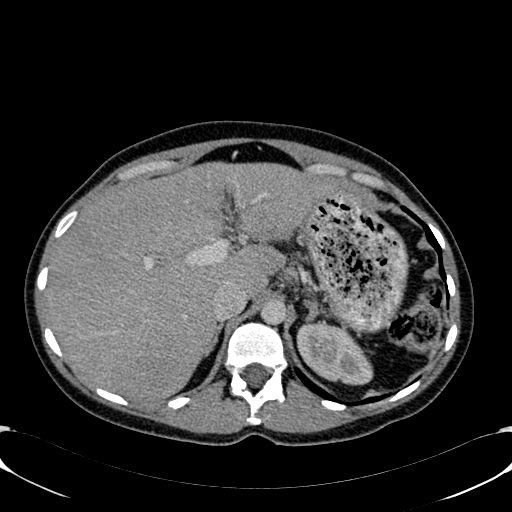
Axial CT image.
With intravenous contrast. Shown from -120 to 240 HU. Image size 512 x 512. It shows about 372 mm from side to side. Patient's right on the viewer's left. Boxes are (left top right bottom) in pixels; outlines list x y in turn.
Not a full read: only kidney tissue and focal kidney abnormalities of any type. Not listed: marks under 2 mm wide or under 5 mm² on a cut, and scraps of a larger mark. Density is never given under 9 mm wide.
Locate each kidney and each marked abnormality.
The right kidney is not seen on this cut. The left renal parenchyma is at (296 321 376 387), at the level of its upper pole.
No focal abnormality is marked in the left kidney on this image.